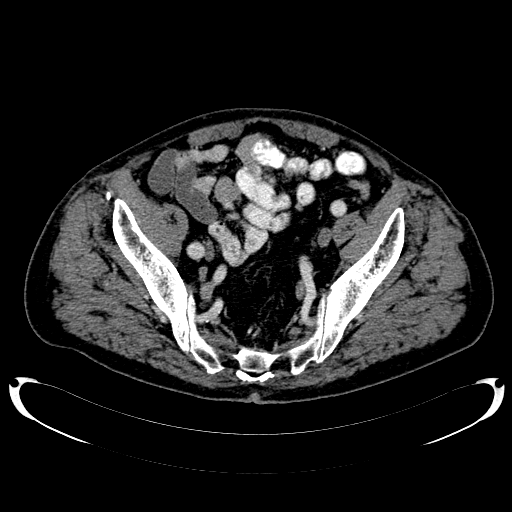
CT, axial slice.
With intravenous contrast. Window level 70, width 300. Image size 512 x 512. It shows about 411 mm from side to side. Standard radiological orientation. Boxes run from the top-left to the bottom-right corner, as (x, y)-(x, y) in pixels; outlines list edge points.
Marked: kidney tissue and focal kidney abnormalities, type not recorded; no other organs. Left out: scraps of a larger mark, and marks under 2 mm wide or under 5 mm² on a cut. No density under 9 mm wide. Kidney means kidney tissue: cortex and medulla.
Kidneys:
This slice is roughly 9 cm below the level of the kidneys and shows no kidney.